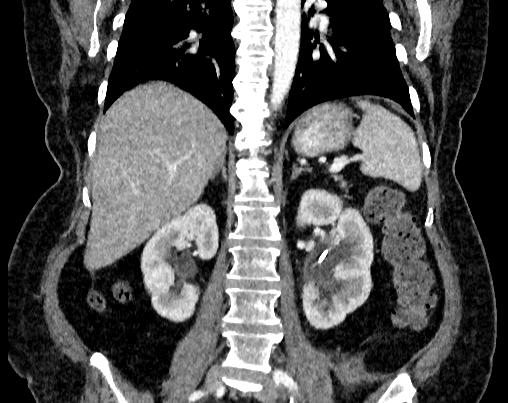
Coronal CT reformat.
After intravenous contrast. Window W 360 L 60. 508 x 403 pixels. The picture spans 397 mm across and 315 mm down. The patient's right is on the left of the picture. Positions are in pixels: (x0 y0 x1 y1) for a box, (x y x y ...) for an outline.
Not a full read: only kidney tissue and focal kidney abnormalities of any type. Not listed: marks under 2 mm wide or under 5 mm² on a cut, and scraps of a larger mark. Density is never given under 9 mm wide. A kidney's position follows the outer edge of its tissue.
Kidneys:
Right kidney (139 203 220 325). Left kidney (295 188 376 331).
No focal abnormality is marked in either kidney on this image.